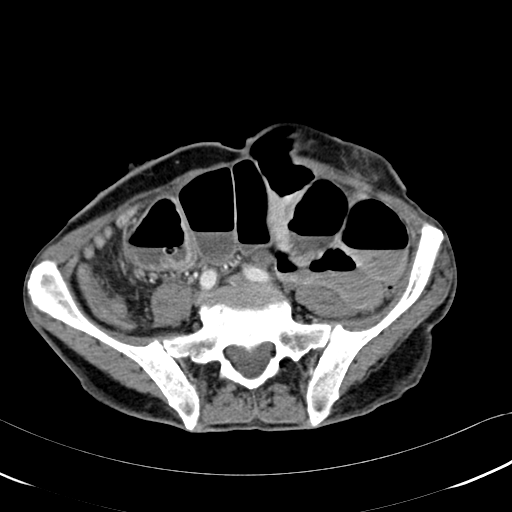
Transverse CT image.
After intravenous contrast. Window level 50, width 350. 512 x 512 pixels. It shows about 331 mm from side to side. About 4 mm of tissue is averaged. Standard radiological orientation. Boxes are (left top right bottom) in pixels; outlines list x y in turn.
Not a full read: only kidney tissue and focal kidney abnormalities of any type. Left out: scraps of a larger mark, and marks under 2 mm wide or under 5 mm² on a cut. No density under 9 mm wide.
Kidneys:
The slice lies below the level of the kidneys, by roughly 9 cm; no kidney tissue is cut.